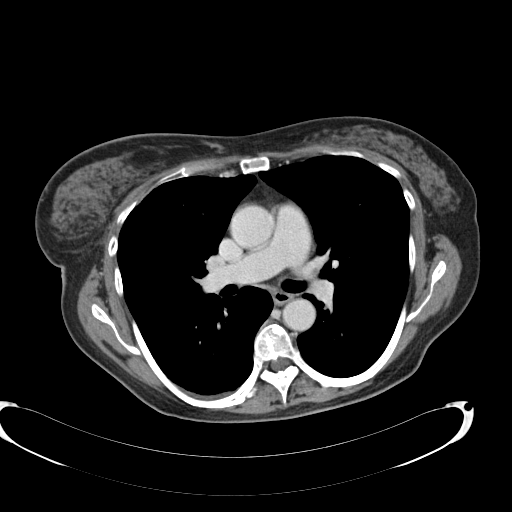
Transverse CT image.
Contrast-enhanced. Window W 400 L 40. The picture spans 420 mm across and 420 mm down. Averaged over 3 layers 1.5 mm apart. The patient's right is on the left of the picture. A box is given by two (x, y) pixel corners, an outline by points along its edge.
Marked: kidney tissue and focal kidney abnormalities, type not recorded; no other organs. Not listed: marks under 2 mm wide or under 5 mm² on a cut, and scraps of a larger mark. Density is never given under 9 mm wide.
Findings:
No kidney is on this slice, which lies roughly 14 cm above the level of the kidneys.